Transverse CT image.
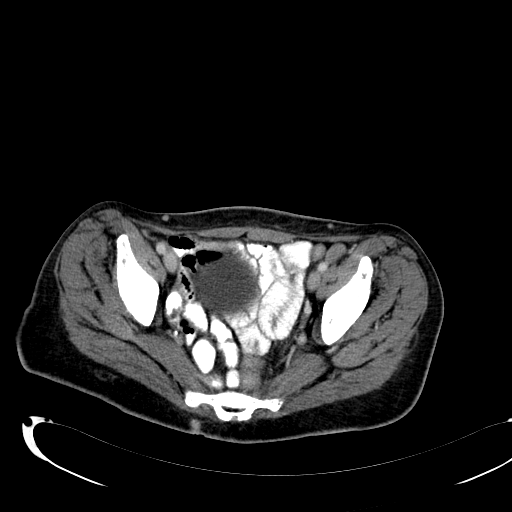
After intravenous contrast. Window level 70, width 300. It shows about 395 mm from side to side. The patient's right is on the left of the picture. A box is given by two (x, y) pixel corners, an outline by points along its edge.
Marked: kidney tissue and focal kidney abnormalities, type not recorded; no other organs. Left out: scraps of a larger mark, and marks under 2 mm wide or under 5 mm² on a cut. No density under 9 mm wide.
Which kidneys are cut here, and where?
No kidney is on this slice, which lies about 10 cm below the level of the kidneys.
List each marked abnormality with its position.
None.